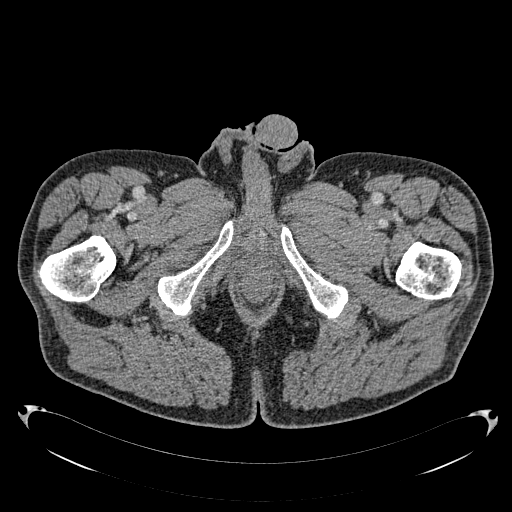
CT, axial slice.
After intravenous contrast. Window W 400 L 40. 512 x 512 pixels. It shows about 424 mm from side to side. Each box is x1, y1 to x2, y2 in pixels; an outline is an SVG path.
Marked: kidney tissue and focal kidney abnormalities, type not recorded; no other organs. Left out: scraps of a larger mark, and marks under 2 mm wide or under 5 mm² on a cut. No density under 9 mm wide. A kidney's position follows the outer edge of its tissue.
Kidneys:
No kidney is on this slice, which lies roughly 24 cm below the level of the kidney.